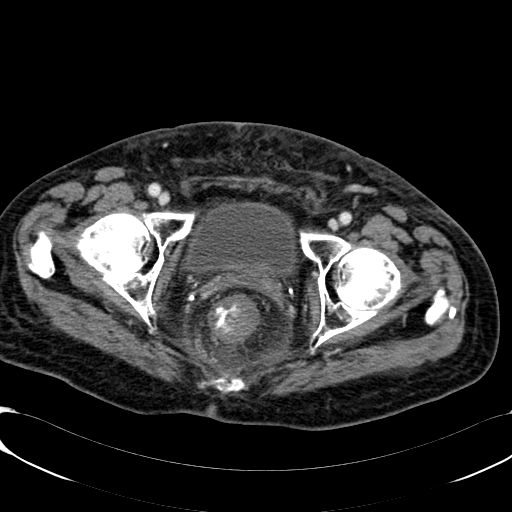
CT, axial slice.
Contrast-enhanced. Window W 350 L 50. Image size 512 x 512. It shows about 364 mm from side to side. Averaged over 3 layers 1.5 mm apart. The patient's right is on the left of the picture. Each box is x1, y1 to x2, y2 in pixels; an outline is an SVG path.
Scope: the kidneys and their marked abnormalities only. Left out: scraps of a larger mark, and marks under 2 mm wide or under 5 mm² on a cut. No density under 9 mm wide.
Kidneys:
The slice lies below the level of the kidneys, by roughly 15 cm; no kidney tissue is cut.